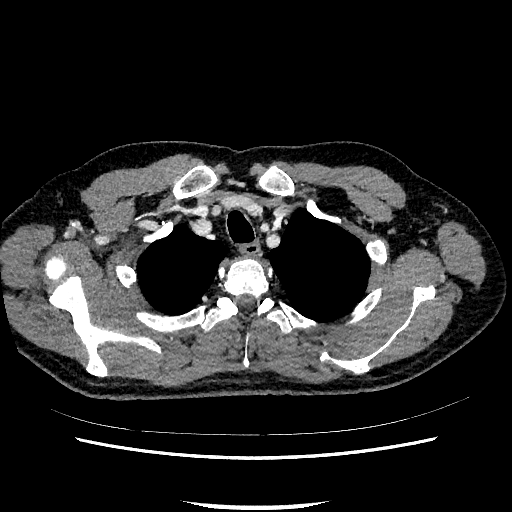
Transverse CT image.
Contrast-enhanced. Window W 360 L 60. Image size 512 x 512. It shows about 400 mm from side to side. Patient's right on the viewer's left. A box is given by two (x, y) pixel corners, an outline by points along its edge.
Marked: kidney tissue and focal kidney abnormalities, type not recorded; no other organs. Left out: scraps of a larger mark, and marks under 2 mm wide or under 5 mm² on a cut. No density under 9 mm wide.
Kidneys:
No kidney is on this slice, which lies roughly 24 cm above the level of the kidneys.